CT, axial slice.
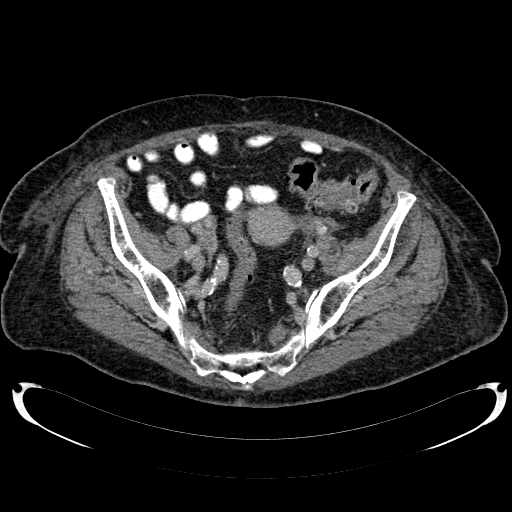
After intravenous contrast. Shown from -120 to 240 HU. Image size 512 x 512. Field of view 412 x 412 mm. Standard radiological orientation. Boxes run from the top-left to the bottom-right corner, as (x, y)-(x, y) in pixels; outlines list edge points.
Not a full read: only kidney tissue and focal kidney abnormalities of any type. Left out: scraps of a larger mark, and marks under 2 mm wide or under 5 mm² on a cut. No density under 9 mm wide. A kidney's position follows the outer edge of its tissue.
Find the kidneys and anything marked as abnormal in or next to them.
The slice lies below the level of the kidneys, by about 9 cm; no kidney tissue is cut.